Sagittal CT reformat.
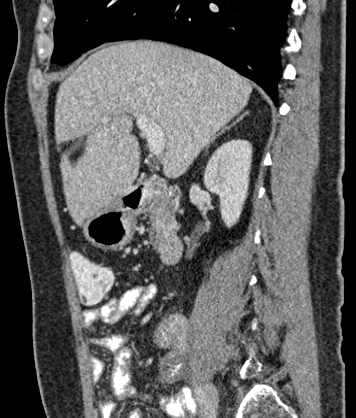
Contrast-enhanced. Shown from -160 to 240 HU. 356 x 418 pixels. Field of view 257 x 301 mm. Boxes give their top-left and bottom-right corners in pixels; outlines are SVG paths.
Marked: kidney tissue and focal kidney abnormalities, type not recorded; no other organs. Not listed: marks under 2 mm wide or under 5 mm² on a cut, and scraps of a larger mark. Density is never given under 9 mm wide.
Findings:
The right renal parenchyma is at x1=201 y1=137 x2=254 y2=230.
The right kidney shows no marked focal lesion here.